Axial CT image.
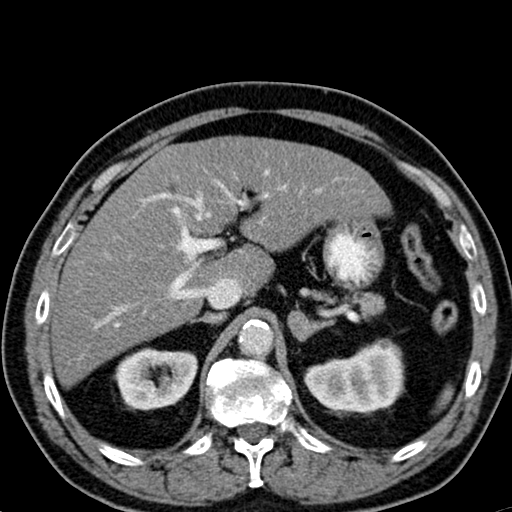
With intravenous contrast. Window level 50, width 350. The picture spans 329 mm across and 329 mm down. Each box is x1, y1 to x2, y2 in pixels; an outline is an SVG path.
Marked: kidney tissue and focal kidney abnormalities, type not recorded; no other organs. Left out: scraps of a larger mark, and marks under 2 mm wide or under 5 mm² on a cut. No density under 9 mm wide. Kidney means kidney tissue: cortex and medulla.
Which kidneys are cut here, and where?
Right kidney tissue: outline M141 350L156 352H186L195 357L197 362L196 375L187 393L186 392L175 404L143 410L134 408L123 398L117 384L116 373L120 363L124 359L129 355Z; the slice crosses its upper pole. Left kidney tissue: outline M378 343L384 350L389 347L391 344L394 345L397 348L402 361L401 382L403 384L401 385L400 391L394 400L395 402L391 404L389 407L378 408L374 411H349L346 409H334L315 397L308 389L305 382V376H307L310 370L330 362L339 361L342 359H350L357 354L362 353L364 349L367 347Z, cut through its upper pole.
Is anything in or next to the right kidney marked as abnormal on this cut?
No. No focal abnormality is recorded in the right kidney on this cut.
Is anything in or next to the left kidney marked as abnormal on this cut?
Yes. 8 mm focal abnormality of the left kidney, anterolateral part, at x1=377 y1=339 x2=392 y2=351.